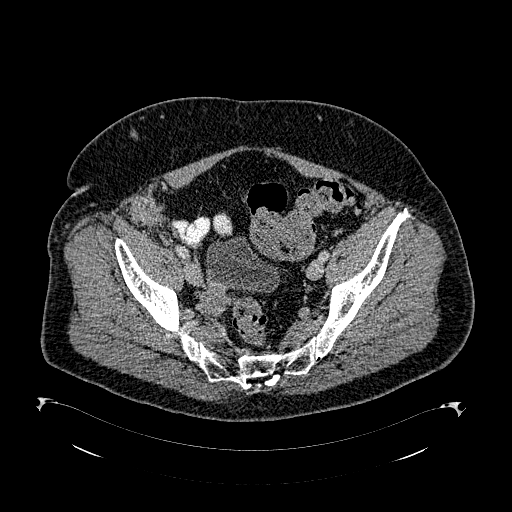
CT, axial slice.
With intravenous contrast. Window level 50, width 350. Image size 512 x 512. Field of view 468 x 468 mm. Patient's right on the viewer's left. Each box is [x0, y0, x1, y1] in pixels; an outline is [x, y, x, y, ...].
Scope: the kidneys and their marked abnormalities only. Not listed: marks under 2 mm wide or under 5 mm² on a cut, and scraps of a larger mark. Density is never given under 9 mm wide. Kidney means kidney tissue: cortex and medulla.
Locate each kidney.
No kidney is on this slice, which lies about 15 cm below the level of the kidneys.
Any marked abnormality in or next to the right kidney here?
No.
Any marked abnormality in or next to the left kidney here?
No.